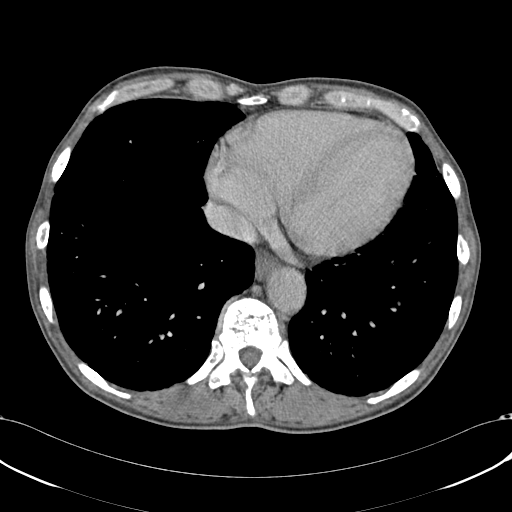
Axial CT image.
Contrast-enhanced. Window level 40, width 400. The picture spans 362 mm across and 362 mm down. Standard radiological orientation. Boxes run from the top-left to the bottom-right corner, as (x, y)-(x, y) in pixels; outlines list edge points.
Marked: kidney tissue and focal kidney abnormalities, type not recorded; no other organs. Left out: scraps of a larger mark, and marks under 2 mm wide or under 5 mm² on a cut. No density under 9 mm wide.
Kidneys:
No kidney is on this slice, which lies about 6 cm above the level of the kidneys.